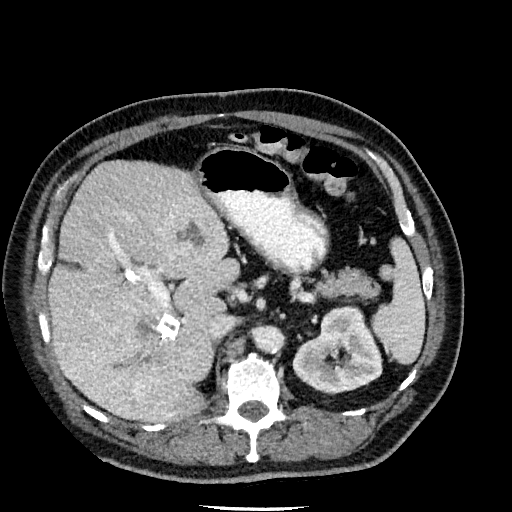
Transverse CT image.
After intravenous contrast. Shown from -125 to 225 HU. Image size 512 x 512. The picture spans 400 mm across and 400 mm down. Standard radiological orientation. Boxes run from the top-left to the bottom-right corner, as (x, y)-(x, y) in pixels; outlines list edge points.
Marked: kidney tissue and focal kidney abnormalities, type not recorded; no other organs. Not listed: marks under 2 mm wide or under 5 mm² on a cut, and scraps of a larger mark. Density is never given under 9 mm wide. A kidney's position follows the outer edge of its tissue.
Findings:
The right renal fossa holds no kidney. Left kidney tissue: (291, 307)-(383, 395), cut through its upper pole.
The left kidney shows no marked abnormality here.